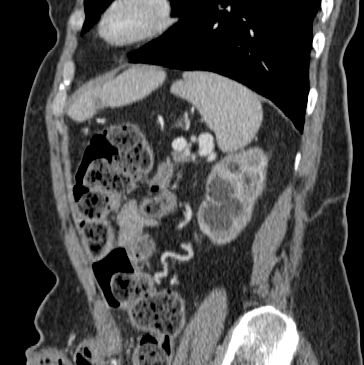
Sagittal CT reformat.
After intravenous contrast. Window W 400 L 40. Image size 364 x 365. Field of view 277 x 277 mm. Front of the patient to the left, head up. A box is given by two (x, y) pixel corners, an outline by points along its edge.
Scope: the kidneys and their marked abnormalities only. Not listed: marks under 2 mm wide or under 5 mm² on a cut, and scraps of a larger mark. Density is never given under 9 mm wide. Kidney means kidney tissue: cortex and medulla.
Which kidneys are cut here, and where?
Left kidney tissue: outline (244, 150) (259, 150) (263, 152) (266, 156) (268, 160) (268, 168) (266, 171) (264, 184) (256, 202) (251, 219) (240, 232) (238, 237) (225, 245) (215, 245) (202, 233) (200, 229) (198, 223) (198, 211) (201, 205) (205, 204) (206, 207) (205, 220) (215, 229) (228, 229) (230, 227) (230, 219) (242, 208) (232, 195) (233, 191) (231, 185) (226, 180) (216, 178) (211, 187) (212, 193) (206, 193) (205, 182) (213, 168) (217, 165) (217, 162) (229, 154) (235, 154) (237, 152) (242, 152).
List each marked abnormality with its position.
No focal abnormality is marked in the left kidney on this image.